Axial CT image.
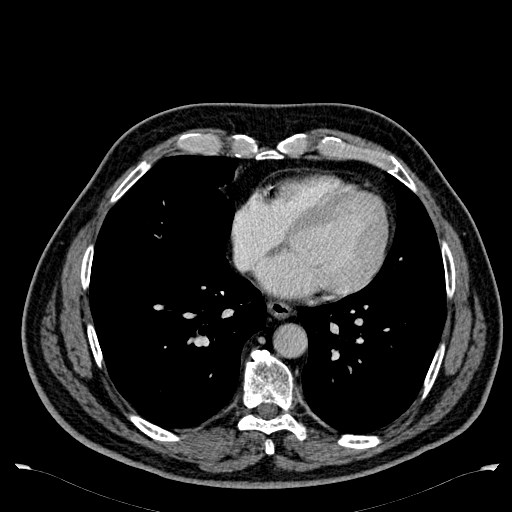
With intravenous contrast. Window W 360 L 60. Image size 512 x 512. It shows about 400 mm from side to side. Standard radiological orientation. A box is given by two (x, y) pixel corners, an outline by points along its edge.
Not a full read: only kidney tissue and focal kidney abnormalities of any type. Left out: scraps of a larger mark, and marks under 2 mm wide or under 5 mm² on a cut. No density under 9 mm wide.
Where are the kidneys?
The slice lies above the level of the kidneys, by about 9 cm; no kidney tissue is cut.
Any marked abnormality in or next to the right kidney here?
No.
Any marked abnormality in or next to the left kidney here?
No.